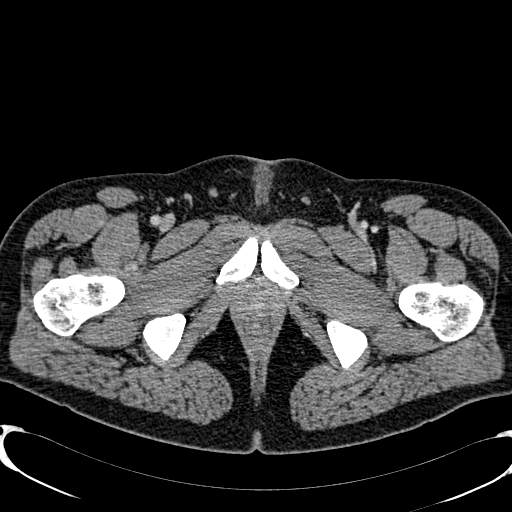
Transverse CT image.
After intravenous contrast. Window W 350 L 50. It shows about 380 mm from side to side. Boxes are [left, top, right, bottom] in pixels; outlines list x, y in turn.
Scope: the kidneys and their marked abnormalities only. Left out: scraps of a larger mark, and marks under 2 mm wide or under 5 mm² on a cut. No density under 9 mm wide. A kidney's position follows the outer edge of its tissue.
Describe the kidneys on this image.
No kidney is on this slice, which lies roughly 25 cm below the level of the kidneys.